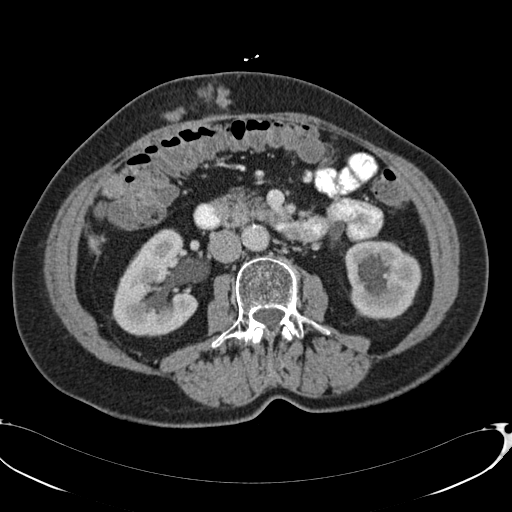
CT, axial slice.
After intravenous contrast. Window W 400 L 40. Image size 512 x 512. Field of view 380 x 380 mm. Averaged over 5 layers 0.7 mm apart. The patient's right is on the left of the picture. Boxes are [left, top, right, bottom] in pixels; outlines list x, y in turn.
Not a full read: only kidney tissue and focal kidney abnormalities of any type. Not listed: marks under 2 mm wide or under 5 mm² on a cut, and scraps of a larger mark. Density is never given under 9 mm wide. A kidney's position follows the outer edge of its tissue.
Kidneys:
The right renal parenchyma is at [111, 227, 200, 337]. Left kidney tissue: [344, 239, 424, 321].
No lesion is recorded in either kidney on this cut.